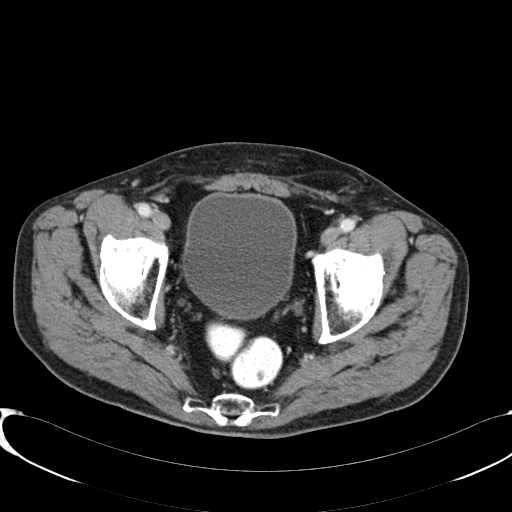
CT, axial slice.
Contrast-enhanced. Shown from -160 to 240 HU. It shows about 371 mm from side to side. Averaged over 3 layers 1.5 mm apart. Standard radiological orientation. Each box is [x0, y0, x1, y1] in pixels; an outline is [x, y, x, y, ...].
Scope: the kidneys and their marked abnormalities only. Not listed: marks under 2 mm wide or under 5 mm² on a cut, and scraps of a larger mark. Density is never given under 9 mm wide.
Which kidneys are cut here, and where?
No kidney is on this slice, which lies roughly 16 cm below the level of the kidneys.
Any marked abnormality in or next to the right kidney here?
No.
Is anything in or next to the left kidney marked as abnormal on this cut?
No.